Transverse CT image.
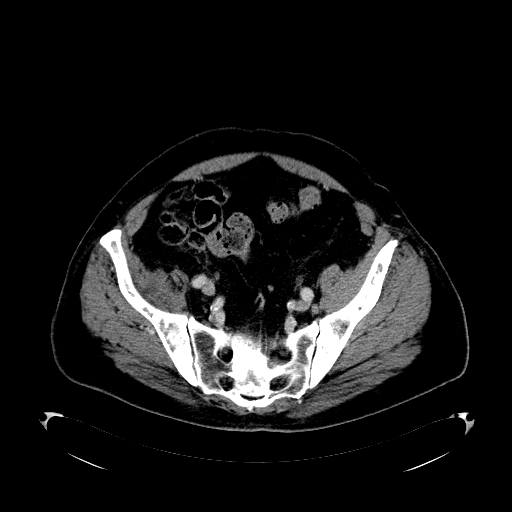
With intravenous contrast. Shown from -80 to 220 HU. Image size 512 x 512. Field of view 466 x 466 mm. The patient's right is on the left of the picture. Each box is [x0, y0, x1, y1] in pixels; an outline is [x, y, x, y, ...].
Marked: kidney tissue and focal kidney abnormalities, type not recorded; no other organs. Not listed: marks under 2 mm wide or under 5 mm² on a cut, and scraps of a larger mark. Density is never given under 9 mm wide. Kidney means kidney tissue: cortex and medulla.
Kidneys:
No kidney is on this slice, which lies about 13 cm below the level of the kidneys.